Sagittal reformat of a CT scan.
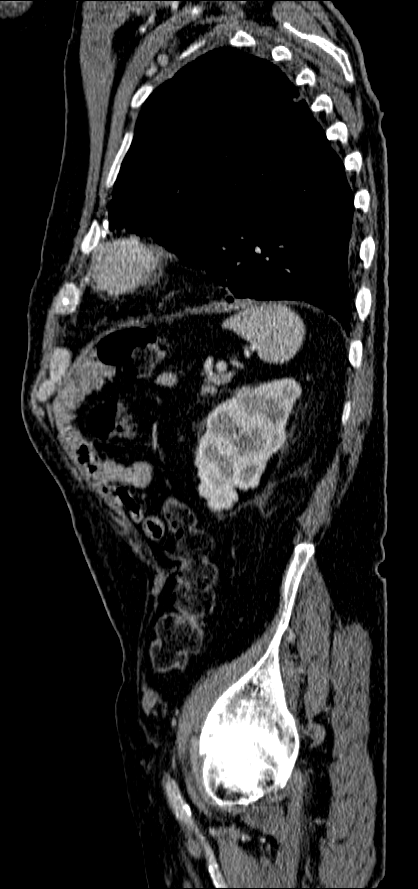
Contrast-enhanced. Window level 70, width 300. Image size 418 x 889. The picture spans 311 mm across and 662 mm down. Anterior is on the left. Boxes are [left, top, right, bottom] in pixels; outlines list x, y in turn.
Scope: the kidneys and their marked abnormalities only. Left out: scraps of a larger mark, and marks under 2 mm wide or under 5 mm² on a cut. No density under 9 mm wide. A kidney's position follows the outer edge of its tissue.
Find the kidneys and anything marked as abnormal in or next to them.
Left kidney [193, 377, 303, 514].